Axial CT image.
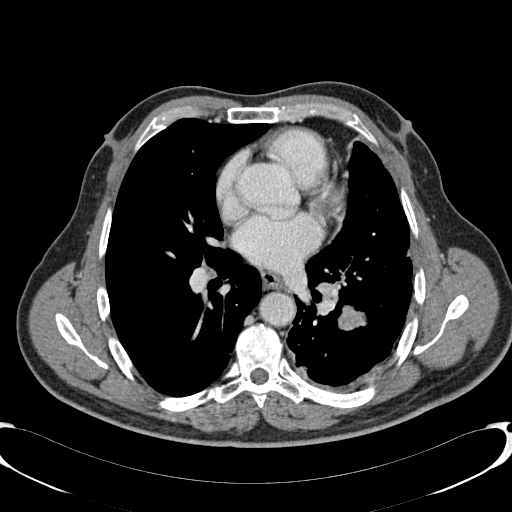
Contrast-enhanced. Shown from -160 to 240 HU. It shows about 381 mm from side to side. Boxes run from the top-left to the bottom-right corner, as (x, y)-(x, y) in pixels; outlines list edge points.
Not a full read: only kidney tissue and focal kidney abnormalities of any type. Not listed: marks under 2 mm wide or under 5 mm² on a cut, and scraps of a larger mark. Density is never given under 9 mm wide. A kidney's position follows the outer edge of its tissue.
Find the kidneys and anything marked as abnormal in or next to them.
This slice is roughly 14 cm above the level of the kidneys and shows no kidney.